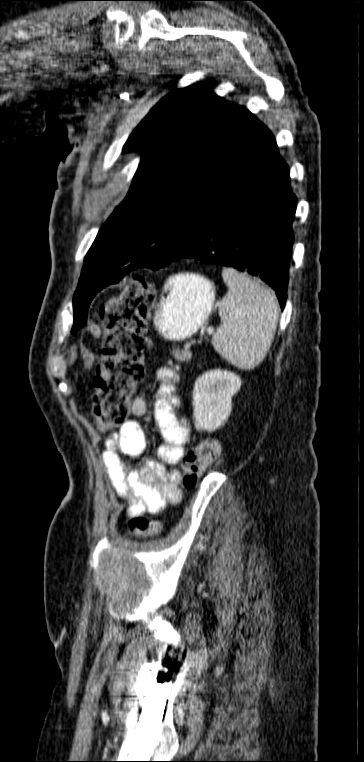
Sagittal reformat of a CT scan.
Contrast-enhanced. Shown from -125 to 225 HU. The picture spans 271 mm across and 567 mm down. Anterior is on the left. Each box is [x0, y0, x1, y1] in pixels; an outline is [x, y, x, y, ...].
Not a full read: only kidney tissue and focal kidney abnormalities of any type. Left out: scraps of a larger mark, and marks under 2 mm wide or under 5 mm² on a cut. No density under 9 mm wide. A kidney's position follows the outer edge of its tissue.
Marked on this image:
Left kidney tissue: outline [211, 369, 223, 369, 225, 371, 236, 373, 240, 376, 242, 383, 238, 391, 232, 397, 232, 409, 228, 419, 224, 422, 223, 425, 218, 429, 213, 429, 211, 431, 200, 431, 200, 429, 194, 421, 194, 384, 201, 375].
No focal abnormality is recorded in the left kidney on this cut.